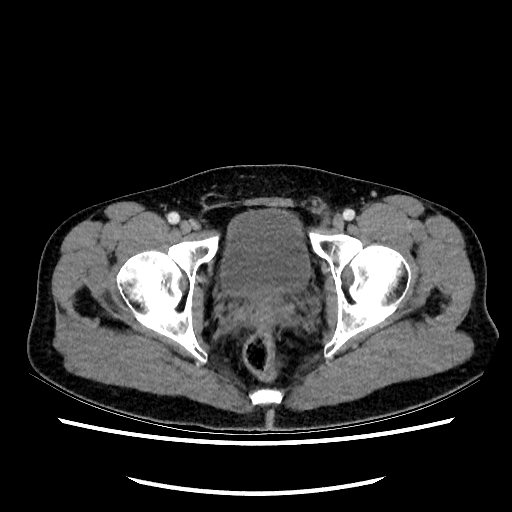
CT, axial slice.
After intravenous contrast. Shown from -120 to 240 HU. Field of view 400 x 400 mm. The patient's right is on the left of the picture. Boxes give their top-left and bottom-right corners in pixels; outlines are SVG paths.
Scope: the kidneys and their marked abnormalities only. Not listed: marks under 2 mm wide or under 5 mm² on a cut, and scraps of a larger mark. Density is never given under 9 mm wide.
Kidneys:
This slice is roughly 18 cm below the level of the kidneys and shows no kidney.